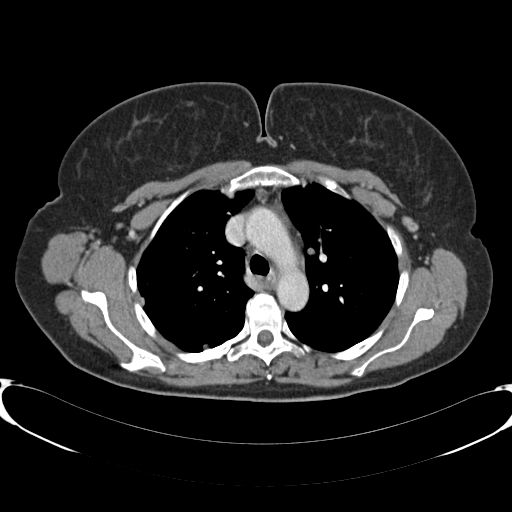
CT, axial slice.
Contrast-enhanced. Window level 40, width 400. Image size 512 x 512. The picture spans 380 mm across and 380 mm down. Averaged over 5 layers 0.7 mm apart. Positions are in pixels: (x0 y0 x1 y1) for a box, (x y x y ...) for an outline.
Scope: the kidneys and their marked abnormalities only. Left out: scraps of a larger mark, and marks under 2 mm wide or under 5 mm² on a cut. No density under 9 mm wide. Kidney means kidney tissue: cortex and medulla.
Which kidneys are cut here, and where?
The slice lies above the level of the kidneys, by about 14 cm; no kidney tissue is cut.
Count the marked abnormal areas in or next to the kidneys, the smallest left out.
None.